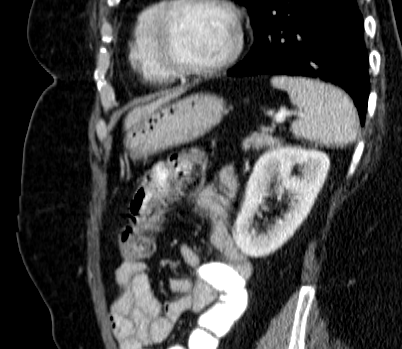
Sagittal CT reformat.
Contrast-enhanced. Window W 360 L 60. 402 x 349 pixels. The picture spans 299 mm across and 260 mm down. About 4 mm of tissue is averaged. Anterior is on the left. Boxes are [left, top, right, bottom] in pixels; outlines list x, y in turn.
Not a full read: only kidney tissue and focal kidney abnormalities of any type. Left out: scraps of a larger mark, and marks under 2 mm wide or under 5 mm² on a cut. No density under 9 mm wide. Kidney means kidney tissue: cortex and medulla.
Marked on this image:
The left renal parenchyma is at [231, 144, 331, 259].
The left kidney shows no marked lesion here.